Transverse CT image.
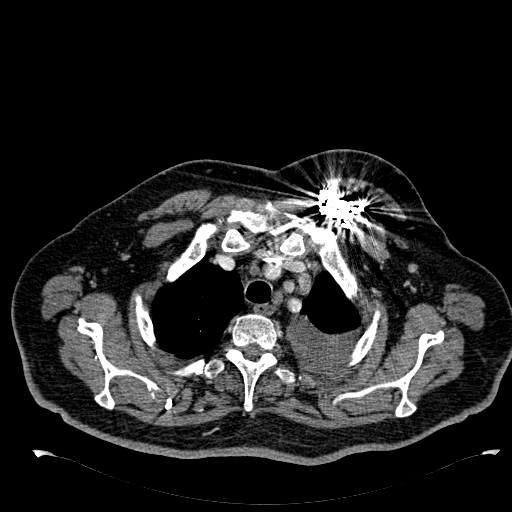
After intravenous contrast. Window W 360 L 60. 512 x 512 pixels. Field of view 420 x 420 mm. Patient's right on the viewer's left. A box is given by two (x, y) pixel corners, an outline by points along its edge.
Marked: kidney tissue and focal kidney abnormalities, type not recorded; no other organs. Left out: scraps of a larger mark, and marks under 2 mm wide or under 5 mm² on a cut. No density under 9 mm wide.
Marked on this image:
This slice is about 23 cm above the level of the kidneys and shows no kidney.